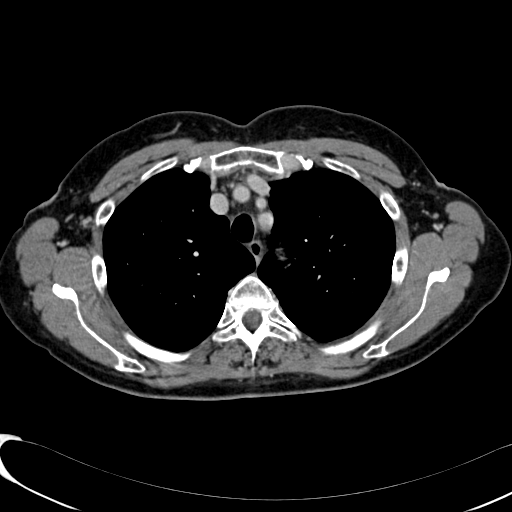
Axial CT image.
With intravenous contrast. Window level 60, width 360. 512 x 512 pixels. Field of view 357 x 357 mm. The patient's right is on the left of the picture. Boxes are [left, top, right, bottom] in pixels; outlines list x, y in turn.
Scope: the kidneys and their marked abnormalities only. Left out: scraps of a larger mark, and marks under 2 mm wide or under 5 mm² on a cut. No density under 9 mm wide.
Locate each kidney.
No kidney is on this slice, which lies about 21 cm above the level of the kidneys.
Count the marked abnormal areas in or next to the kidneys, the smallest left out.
None.